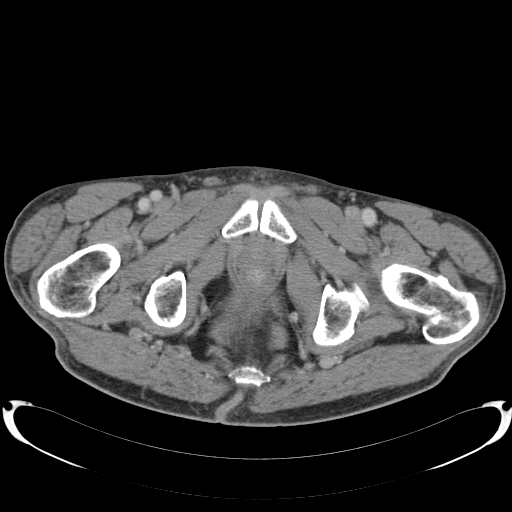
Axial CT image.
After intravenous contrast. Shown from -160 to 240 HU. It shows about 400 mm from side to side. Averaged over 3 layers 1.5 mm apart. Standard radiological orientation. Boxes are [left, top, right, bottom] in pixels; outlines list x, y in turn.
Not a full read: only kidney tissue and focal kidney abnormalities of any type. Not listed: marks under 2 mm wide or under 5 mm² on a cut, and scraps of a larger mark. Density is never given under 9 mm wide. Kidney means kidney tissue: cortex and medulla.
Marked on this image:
No kidney is on this slice, which lies about 18 cm below the level of the kidneys.